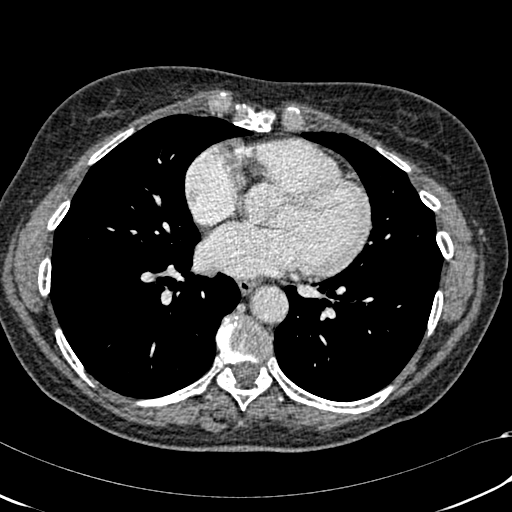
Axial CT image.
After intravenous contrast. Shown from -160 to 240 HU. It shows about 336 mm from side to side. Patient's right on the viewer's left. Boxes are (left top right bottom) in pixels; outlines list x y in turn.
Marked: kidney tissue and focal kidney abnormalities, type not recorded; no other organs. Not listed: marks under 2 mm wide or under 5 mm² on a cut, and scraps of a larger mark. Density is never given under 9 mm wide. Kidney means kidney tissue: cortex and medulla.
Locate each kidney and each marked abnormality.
This slice is roughly 10 cm above the level of the kidneys and shows no kidney.